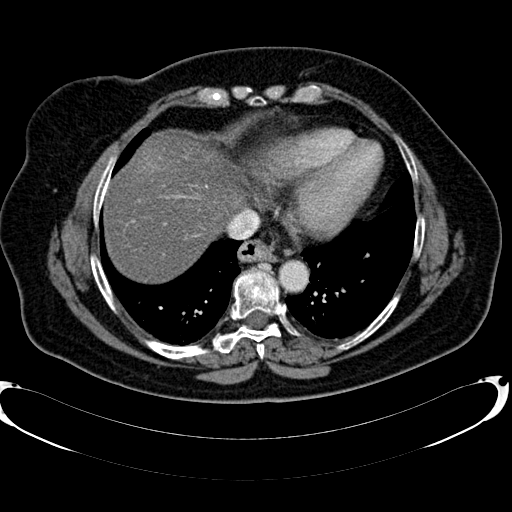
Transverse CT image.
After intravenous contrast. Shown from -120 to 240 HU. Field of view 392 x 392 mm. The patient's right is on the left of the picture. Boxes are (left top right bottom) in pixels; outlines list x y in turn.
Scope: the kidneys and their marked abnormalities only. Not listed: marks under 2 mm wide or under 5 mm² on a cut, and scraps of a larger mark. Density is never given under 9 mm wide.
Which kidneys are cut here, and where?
This slice is about 7 cm above the level of the kidneys and shows no kidney.
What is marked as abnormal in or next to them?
None.